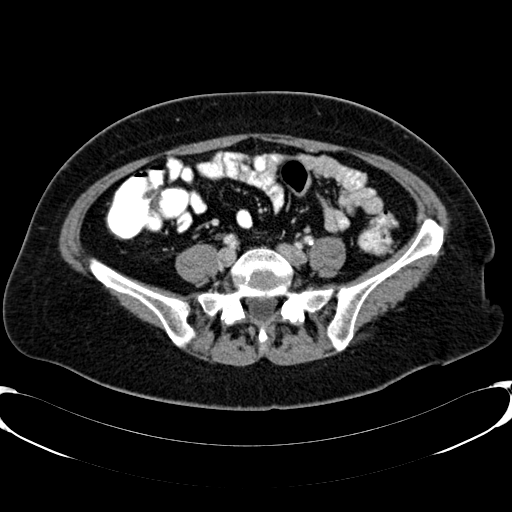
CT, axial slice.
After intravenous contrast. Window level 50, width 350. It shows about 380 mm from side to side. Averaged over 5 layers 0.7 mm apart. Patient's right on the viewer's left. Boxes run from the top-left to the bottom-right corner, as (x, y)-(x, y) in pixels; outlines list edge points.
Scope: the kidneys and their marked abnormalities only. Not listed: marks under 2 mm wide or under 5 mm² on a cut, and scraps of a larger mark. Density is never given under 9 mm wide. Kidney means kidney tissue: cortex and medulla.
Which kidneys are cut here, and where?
This slice is roughly 3 cm below the level of the kidney and shows no kidney.
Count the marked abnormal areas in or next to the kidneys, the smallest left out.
None.